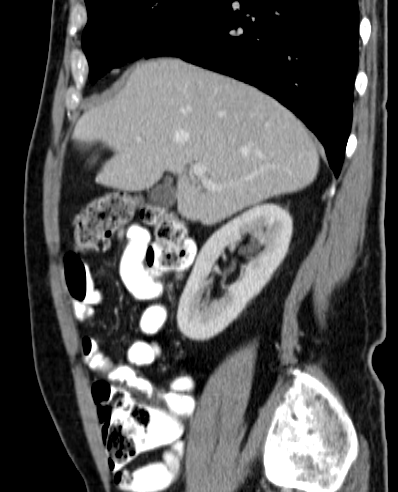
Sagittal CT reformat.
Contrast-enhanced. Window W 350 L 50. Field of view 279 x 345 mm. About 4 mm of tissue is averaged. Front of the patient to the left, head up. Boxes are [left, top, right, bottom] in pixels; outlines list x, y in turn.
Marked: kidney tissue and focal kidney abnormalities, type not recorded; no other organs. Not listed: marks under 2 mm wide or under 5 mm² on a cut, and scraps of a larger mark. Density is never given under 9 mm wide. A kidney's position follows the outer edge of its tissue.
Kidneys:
Right kidney [175, 201, 293, 343].
No focal abnormality is marked in the right kidney on this image.